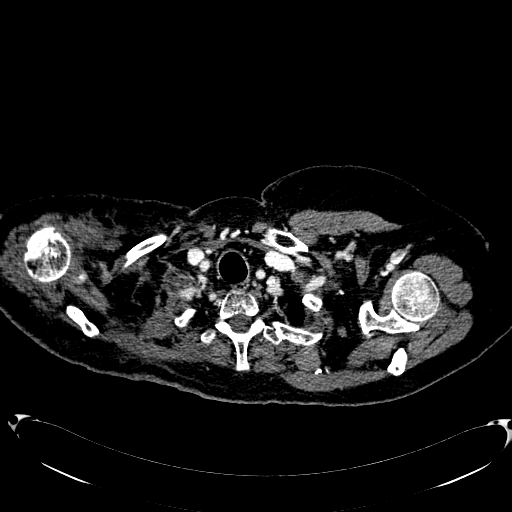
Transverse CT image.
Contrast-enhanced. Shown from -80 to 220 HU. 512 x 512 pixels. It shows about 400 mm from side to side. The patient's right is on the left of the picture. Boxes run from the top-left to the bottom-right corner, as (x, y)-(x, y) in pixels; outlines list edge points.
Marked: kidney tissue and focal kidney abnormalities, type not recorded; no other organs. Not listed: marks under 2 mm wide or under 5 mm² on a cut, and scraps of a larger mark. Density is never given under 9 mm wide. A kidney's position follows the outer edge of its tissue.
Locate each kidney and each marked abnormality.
This slice is about 25 cm above the level of the kidneys and shows no kidney.